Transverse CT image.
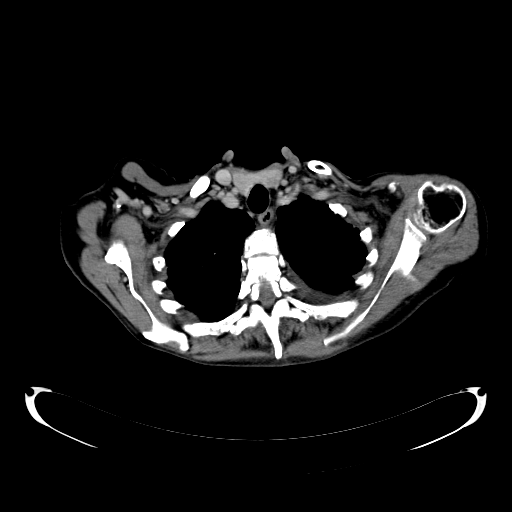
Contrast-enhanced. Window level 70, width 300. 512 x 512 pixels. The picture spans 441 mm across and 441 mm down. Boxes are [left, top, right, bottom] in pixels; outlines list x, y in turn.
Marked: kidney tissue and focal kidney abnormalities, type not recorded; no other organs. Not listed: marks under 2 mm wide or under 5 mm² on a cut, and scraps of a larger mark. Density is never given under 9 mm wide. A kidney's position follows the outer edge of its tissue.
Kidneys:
The slice lies above the level of the kidneys, by roughly 20 cm; no kidney tissue is cut.